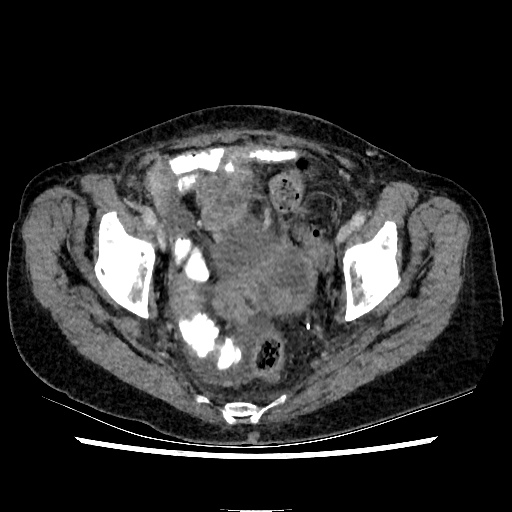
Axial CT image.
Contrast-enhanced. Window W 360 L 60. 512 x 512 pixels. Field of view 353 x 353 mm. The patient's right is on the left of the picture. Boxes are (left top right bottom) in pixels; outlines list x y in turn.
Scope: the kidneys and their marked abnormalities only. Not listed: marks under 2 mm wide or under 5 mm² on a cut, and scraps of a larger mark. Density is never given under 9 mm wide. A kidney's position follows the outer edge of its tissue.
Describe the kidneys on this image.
This slice is roughly 12 cm below the level of the kidneys and shows no kidney.